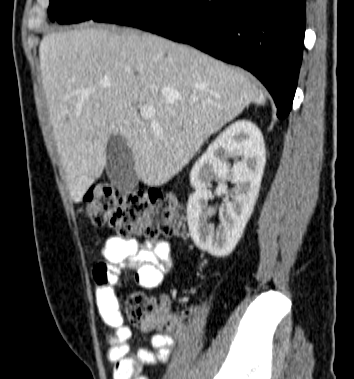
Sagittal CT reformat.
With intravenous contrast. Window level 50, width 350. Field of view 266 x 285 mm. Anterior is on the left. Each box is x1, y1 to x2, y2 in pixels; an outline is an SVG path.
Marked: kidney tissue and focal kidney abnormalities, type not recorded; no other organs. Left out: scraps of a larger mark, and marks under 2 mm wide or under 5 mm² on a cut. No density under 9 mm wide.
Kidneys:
Right kidney tissue: outline M235 122H249L259 128L262 135L265 138L266 162L257 201L234 248L233 253H231L227 257H216L203 251L194 243L192 239L187 221L186 210L191 194L194 190L190 180V174L192 168L209 146L228 126Z.
No focal abnormality is marked in the right kidney on this image.